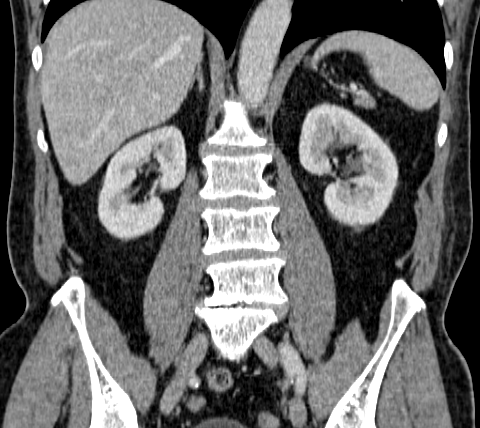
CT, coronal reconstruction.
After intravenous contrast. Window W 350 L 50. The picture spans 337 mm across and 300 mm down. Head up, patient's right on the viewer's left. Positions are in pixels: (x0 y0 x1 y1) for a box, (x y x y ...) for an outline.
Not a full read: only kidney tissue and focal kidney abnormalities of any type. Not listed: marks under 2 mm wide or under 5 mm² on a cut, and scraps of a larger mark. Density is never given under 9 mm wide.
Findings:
Right kidney tissue: outline (163 126 175 126 182 134 186 151 185 175 178 186 171 191 166 191 159 181 163 172 161 162 157 157 152 156 149 158 148 161 140 165 136 169 135 177 128 190 129 201 131 203 141 203 145 199 147 199 151 194 158 195 163 205 162 219 151 233 148 233 141 238 134 238 132 240 122 240 120 238 116 238 105 229 99 218 99 195 104 184 108 166 111 163 111 160 116 152 122 147 124 147 127 143 153 130 158 130). Left kidney tissue: outline (323 103 329 103 337 107 343 107 347 111 351 111 354 115 363 120 389 146 390 150 396 159 399 175 397 177 396 186 394 188 392 201 382 218 372 225 365 225 363 227 351 227 349 225 343 225 330 215 327 211 325 203 325 190 330 182 335 182 337 180 341 182 350 182 352 186 353 184 353 178 361 172 360 167 362 165 362 154 356 146 352 144 343 145 339 143 339 139 337 137 335 140 335 143 327 149 327 155 330 160 330 167 332 173 321 173 319 175 309 173 300 162 300 135 302 133 302 128 306 116 314 107 317 107).
No focal abnormality is marked in the left kidney on this image.